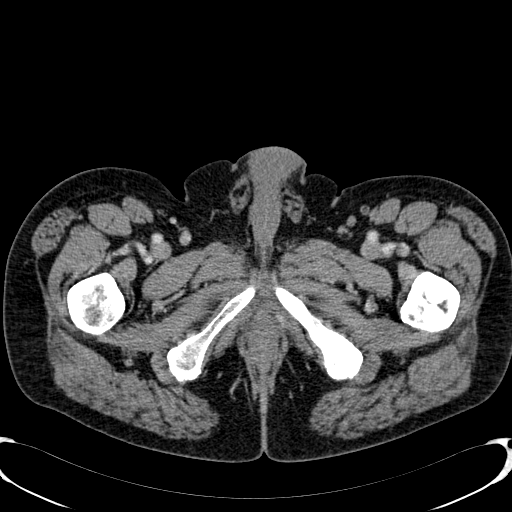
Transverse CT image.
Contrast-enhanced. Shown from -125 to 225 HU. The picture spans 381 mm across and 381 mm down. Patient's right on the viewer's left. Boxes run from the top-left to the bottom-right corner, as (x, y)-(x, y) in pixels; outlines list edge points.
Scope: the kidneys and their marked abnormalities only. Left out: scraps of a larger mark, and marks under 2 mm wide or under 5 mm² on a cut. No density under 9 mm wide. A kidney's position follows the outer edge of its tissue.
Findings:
No kidney is on this slice, which lies roughly 23 cm below the level of the kidneys.